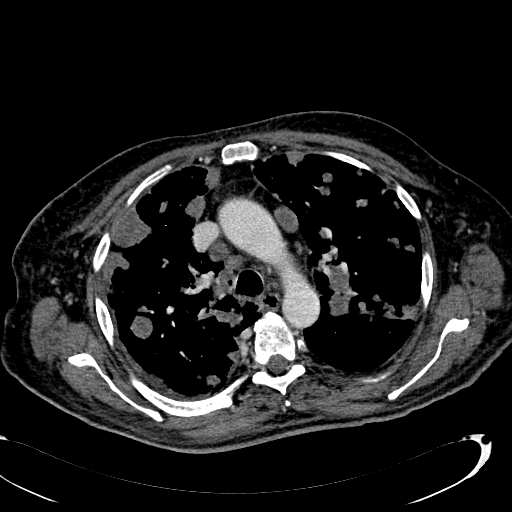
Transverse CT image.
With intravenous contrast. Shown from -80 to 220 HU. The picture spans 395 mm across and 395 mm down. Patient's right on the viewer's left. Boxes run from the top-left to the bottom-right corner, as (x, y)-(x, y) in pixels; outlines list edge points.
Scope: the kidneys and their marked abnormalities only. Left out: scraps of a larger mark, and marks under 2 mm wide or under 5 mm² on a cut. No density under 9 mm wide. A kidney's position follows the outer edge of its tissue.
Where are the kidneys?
This slice is roughly 17 cm above the level of the kidneys and shows no kidney.
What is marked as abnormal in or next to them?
None.